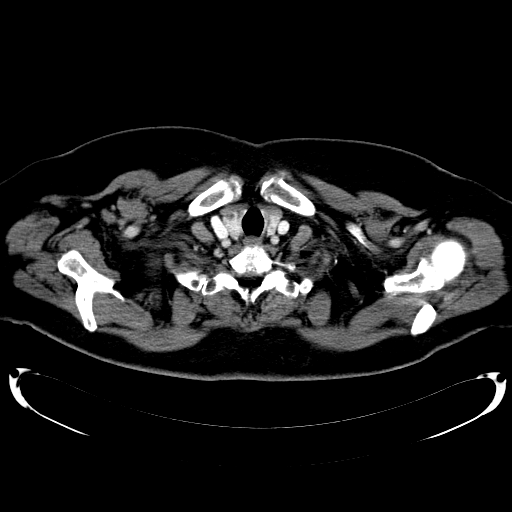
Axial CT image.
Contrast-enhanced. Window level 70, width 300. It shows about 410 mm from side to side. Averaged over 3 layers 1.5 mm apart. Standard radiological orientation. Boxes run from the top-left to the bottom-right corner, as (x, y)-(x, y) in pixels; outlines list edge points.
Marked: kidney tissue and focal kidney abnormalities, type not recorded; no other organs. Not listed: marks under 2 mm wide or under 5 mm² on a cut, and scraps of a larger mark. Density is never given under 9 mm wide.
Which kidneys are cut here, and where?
This slice is roughly 32 cm above the level of the kidney and shows no kidney.
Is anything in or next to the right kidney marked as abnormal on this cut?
No.
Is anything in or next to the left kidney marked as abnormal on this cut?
No.